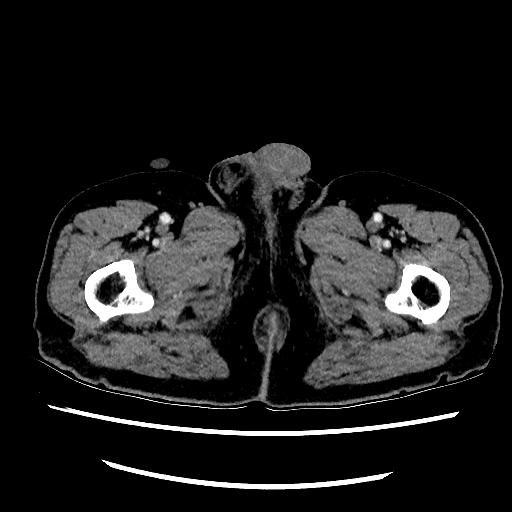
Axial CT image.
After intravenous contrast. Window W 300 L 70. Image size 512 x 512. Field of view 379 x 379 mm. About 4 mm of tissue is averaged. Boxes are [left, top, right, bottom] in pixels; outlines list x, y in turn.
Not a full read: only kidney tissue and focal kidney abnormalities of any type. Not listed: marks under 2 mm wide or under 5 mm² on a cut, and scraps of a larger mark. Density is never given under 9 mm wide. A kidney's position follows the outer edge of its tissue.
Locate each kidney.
This slice is about 26 cm below the level of the kidneys and shows no kidney.
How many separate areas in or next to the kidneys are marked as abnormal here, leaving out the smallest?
None.